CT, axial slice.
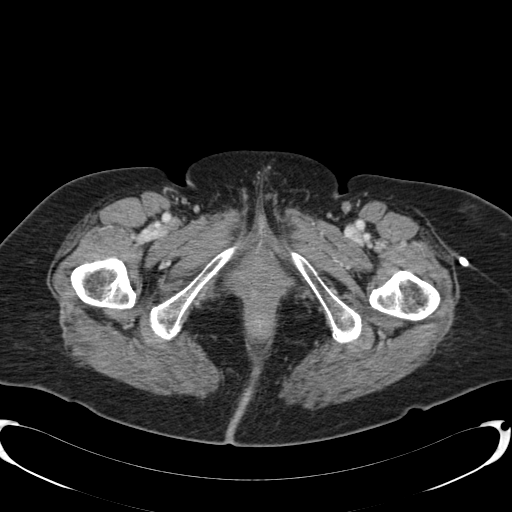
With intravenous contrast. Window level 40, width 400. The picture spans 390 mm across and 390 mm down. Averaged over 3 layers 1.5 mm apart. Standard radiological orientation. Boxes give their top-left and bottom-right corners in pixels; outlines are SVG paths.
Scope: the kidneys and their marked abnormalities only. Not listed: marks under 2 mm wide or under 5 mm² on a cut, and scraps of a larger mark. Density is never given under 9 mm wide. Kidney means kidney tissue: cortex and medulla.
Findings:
The slice lies below the level of the kidney, by roughly 21 cm; no kidney tissue is cut.